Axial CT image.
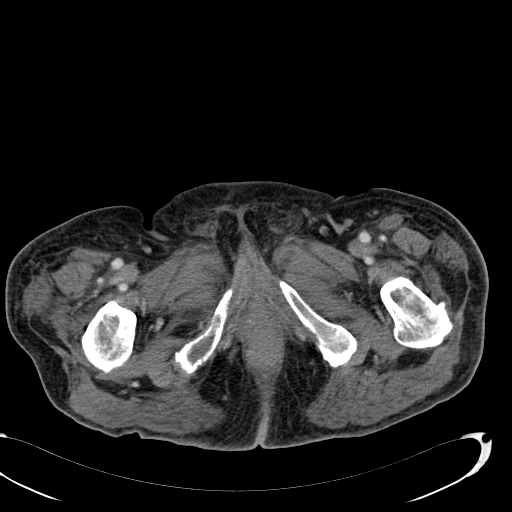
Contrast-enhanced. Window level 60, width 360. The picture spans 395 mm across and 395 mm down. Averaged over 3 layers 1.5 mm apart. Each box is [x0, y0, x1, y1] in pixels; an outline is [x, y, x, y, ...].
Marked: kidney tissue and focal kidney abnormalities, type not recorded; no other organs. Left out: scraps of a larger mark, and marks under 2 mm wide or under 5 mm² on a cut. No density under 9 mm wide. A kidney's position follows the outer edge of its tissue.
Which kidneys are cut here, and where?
This slice is about 18 cm below the level of the kidneys and shows no kidney.
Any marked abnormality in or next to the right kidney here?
No.
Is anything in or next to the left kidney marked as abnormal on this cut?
No.